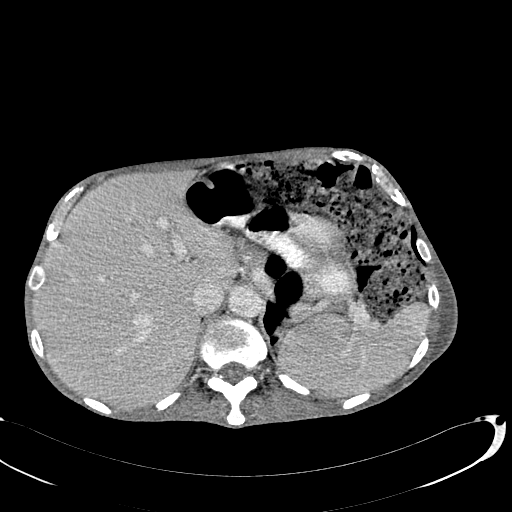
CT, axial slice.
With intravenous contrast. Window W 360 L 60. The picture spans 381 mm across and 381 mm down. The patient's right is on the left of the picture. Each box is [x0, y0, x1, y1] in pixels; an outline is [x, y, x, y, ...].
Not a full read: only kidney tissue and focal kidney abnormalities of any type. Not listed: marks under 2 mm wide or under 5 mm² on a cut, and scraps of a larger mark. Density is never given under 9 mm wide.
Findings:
This slice is roughly 5 cm above the level of the kidney and shows no kidney.